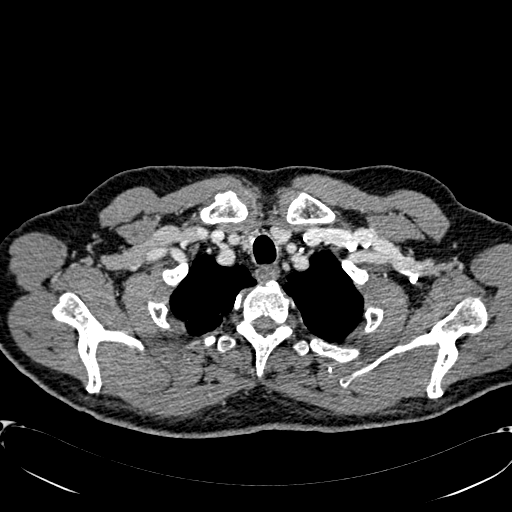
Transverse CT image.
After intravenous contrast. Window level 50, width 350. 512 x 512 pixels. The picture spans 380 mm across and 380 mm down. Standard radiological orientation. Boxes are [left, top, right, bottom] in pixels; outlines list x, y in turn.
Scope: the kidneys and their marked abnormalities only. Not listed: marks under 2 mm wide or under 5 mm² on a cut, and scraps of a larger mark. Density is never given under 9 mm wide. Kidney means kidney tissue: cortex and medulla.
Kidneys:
The slice lies above the level of the kidney, by about 25 cm; no kidney tissue is cut.